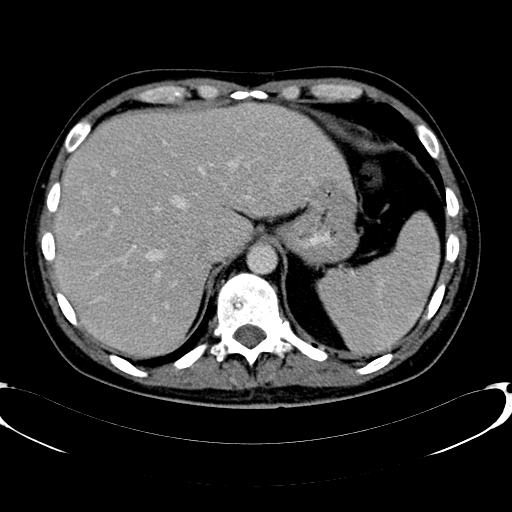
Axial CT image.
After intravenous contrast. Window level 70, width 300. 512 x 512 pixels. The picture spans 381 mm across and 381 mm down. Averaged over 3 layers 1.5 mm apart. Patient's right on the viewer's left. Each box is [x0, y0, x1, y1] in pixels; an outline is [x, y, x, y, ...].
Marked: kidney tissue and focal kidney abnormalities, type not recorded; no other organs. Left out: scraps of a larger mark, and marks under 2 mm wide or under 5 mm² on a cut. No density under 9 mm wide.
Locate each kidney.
This slice is less than 3 cm above the level of the kidneys and shows no kidney.
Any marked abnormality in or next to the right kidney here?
No.
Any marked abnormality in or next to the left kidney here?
No.